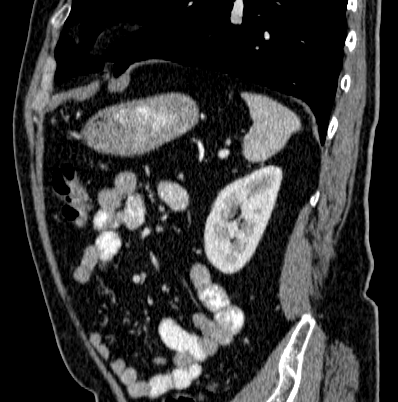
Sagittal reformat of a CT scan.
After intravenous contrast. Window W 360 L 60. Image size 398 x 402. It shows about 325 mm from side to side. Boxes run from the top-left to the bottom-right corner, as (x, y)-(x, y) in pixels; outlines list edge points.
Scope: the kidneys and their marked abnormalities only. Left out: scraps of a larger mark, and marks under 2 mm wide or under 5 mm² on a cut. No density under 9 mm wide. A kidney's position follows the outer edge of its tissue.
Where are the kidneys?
Left kidney (202, 163)-(284, 276).
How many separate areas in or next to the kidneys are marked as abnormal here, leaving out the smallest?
None.
No focal abnormality is marked in the left kidney on this image.